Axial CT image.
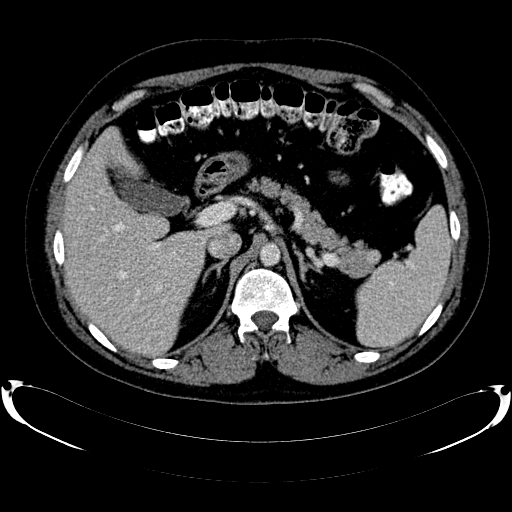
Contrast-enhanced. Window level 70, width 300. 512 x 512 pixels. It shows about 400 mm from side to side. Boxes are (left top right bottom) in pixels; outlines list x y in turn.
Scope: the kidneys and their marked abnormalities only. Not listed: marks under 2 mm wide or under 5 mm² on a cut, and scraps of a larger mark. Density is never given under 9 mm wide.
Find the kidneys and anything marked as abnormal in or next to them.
The slice lies above the level of the kidneys, by less than 3 cm; no kidney tissue is cut.